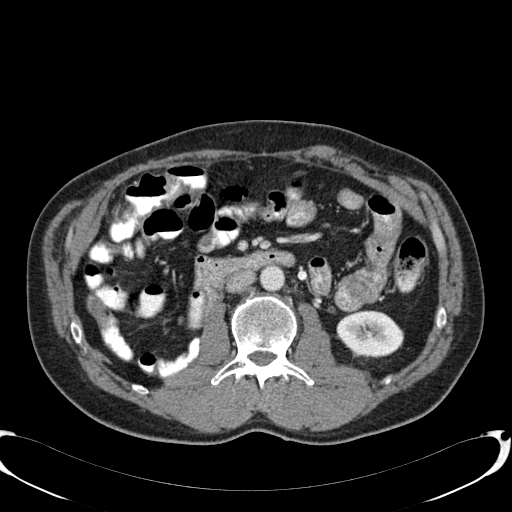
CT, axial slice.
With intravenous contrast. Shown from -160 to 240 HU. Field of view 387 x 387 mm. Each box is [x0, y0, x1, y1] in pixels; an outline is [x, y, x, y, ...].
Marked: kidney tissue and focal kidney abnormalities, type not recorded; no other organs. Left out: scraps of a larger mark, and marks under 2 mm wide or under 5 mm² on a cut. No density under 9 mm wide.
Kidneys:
No right kidney on this image. The left renal parenchyma is at [335, 309, 406, 358], at the level of its lower pole.
The left kidney shows no marked lesion here.